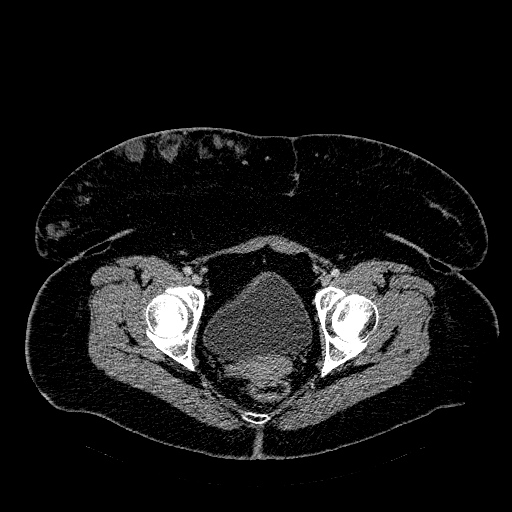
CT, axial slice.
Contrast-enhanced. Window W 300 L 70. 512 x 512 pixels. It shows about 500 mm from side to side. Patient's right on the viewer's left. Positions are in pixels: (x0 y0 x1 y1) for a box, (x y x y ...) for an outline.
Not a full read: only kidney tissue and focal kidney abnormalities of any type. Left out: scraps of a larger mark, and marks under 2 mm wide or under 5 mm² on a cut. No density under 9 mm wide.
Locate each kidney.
No kidney is on this slice, which lies about 20 cm below the level of the kidneys.
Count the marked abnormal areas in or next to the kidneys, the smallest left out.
None.